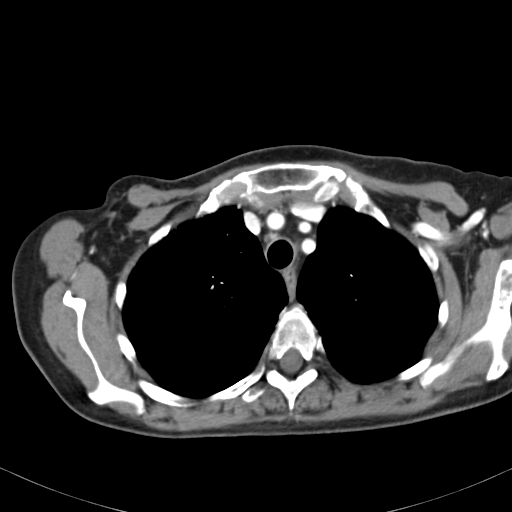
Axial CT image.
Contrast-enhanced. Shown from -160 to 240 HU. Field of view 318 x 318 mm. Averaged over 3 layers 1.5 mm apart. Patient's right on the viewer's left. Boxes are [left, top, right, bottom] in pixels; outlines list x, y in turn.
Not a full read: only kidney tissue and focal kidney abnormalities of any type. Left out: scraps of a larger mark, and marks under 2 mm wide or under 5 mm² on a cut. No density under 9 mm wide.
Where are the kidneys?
The slice lies above the level of the kidneys, by roughly 20 cm; no kidney tissue is cut.
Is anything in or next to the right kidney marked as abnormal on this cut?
No.
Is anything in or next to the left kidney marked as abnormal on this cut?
No.